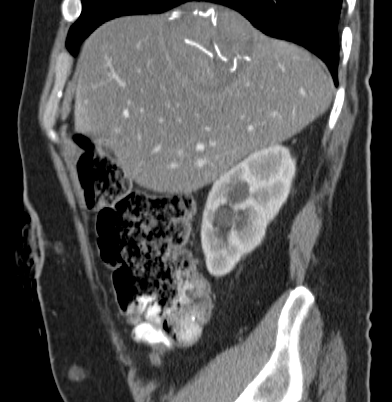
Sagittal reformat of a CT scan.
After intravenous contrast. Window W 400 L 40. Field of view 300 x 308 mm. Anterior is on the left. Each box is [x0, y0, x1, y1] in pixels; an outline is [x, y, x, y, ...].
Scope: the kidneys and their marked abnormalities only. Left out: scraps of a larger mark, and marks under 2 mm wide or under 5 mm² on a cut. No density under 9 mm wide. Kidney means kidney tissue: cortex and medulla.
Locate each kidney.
Right kidney tissue: outline [270, 145, 282, 145, 284, 147, 287, 147, 295, 162, 296, 169, 292, 179, 292, 185, 287, 200, 283, 204, 276, 216, 267, 225, 266, 232, 261, 243, 252, 252, 242, 257, 241, 260, 235, 266, 235, 268, 225, 276, 212, 276, 206, 266, 206, 257, 203, 252, 201, 240, 203, 211, 205, 209, 211, 187, 215, 180, 225, 171, 254, 151].
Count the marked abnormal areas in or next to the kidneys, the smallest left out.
None.
No focal abnormality is marked in the right kidney on this image.